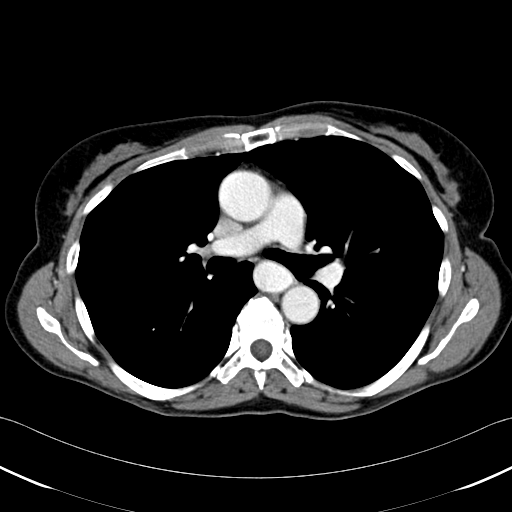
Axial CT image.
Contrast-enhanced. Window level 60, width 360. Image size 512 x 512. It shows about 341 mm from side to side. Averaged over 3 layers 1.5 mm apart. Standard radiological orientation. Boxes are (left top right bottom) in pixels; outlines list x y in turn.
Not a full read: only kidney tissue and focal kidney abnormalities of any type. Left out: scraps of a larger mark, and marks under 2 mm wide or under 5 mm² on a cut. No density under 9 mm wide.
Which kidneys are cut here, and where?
No kidney is on this slice, which lies roughly 12 cm above the level of the kidneys.
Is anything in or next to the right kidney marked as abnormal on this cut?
No.
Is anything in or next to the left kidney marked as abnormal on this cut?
No.